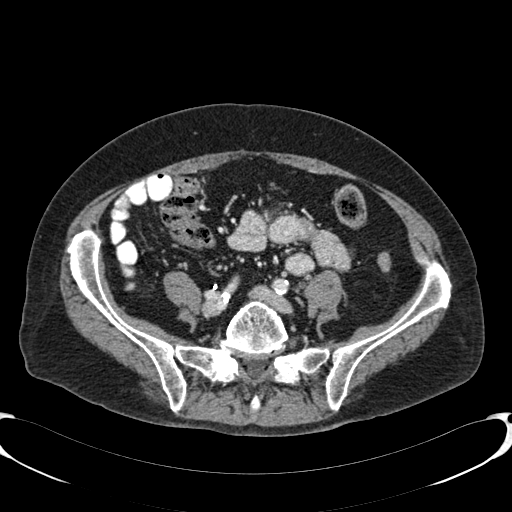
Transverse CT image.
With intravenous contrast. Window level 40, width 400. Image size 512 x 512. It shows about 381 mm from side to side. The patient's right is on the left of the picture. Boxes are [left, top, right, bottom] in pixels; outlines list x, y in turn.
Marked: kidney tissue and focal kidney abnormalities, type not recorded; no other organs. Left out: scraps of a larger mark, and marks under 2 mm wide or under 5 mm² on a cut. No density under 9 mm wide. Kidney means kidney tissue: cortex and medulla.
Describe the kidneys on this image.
The slice lies below the level of the kidney, by roughly 3 cm; no kidney tissue is cut.